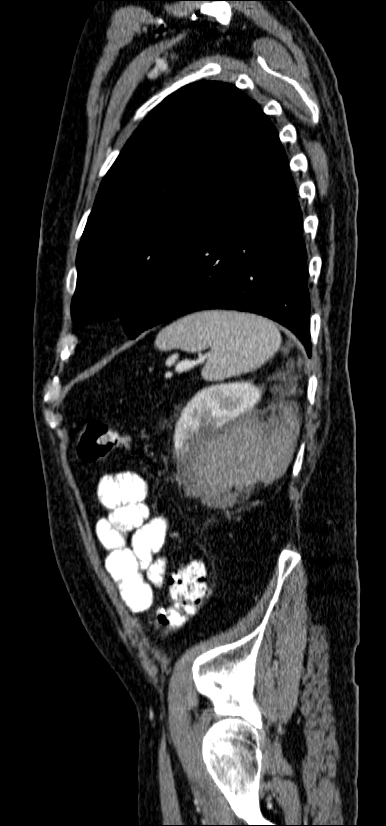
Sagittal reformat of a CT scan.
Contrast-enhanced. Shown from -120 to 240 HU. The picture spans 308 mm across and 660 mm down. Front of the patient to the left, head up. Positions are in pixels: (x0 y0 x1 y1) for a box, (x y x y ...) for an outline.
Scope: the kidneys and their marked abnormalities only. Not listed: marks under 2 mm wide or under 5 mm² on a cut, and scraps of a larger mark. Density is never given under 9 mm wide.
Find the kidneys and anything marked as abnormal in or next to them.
Left kidney tissue: outline (223 383 249 383 257 387 260 391 259 400 257 403 259 407 251 411 241 413 239 417 236 419 204 419 197 426 198 430 194 432 192 434 192 437 188 438 187 441 182 445 180 450 181 454 179 458 175 458 175 428 184 407 195 394 197 394 203 389 207 387 212 387 214 385 220 385).
Abnormality of the left kidney, 112 by 75 mm, outline (274 398 292 398 297 404 296 408 301 417 300 432 297 435 297 439 295 442 295 451 289 466 282 475 269 484 264 484 262 481 261 481 257 484 252 485 250 487 250 490 246 490 239 496 236 496 233 501 234 503 230 507 210 507 201 501 203 498 200 496 195 496 191 494 189 490 186 490 186 487 176 475 177 472 175 459 179 457 181 454 179 449 182 446 182 444 187 440 186 438 192 436 192 432 194 432 197 429 196 427 202 419 234 419 240 413 243 413 245 411 250 411 257 407 269 406); mean about 50 HU, lower than the kidney tissue beside it (about 120 HU). Abnormality of the left kidney, 23 by 22 mm, at (273 371 297 397); about 0 HU inside.
Summary: two separate marked areas, the largest 112 by 75 mm on the left.